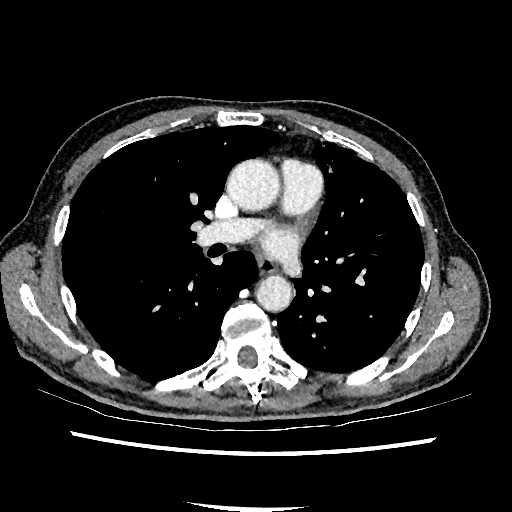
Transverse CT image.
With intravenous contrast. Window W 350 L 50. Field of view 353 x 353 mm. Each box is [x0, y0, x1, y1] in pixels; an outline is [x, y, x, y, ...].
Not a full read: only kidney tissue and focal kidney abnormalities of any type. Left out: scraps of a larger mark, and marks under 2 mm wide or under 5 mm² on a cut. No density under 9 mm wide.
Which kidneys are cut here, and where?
The slice lies above the level of the kidneys, by roughly 12 cm; no kidney tissue is cut.
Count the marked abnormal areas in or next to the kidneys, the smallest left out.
None.